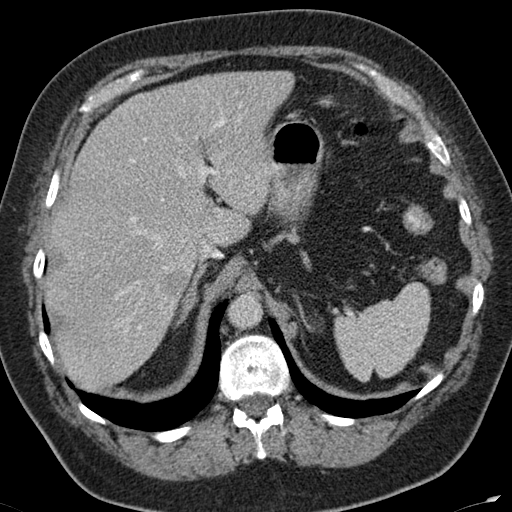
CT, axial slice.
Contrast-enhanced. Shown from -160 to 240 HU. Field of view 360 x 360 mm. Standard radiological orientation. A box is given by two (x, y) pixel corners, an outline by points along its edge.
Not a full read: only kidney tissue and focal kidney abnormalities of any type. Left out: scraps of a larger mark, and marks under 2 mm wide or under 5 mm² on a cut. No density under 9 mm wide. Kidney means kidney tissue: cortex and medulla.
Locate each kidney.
This slice is less than 3 cm above the level of the kidneys and shows no kidney.
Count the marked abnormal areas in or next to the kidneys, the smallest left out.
None.